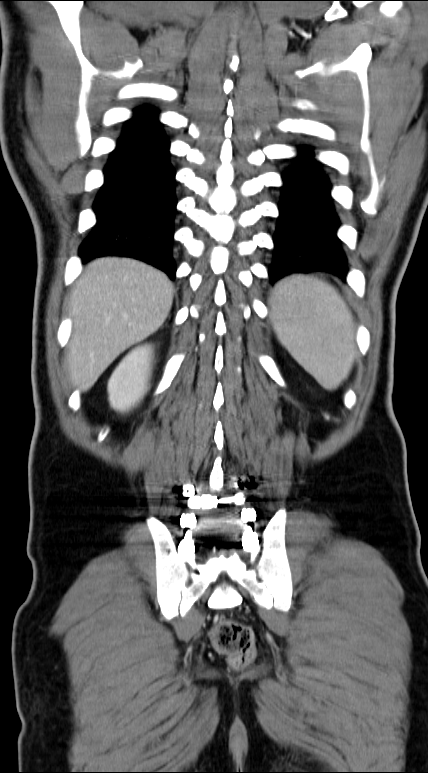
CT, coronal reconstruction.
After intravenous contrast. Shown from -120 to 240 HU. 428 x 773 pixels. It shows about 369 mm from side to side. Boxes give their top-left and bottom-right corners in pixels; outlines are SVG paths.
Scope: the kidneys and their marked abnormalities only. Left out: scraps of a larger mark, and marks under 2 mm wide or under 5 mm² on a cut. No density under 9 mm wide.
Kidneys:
The right renal parenchyma is at x1=106 y1=344 x2=154 y2=411. The left kidney is not seen on this cut.
No focal abnormality is recorded in the right kidney on this cut.